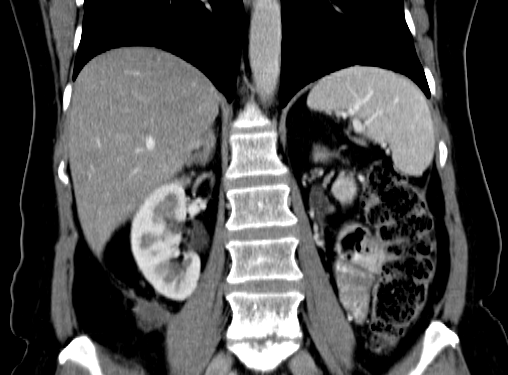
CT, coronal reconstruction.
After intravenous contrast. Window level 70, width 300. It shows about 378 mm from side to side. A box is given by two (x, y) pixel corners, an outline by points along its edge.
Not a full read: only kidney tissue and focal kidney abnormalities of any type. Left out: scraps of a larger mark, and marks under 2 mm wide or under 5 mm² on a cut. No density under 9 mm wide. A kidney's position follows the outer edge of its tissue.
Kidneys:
Right kidney tissue: outline (181, 178) (187, 180) (184, 188) (185, 195) (187, 197) (187, 208) (185, 212) (185, 218) (179, 225) (181, 233) (179, 256) (173, 260) (180, 264) (184, 259) (184, 254) (186, 252) (192, 251) (199, 256) (201, 266) (199, 279) (194, 292) (186, 300) (176, 301) (169, 300) (157, 292) (141, 272) (132, 252) (131, 231) (133, 217) (142, 201) (156, 188) (165, 183) (171, 182) (173, 180) (179, 180). Left kidney tissue: in two parts, outline (316, 147) (323, 147) (332, 154) (331, 158) (326, 163) (315, 163) (313, 161) (312, 154) (314, 148) and outline (341, 172) (351, 174) (357, 184) (357, 193) (354, 200) (352, 203) (346, 206) (342, 206) (332, 195) (332, 185).
No focal abnormality is recorded in either kidney on this cut.